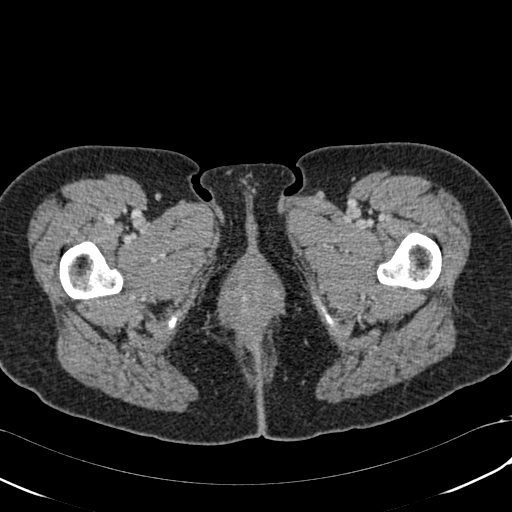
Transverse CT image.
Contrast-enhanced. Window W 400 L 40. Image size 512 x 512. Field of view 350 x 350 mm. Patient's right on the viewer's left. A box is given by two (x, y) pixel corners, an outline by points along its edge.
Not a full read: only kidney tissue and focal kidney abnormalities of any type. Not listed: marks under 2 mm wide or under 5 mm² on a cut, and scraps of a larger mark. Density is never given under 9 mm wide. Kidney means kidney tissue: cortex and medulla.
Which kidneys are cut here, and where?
The slice lies below the level of the kidneys, by roughly 21 cm; no kidney tissue is cut.
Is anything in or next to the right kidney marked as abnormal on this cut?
No.
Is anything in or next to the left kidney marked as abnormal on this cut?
No.